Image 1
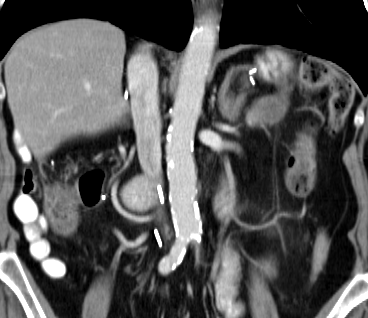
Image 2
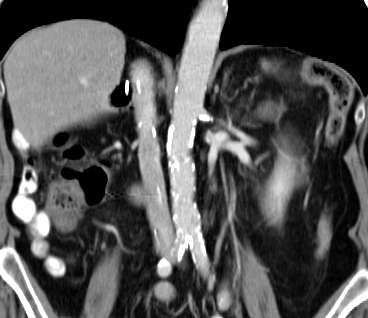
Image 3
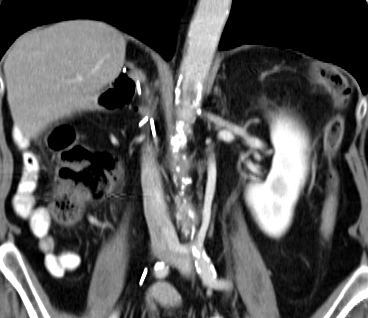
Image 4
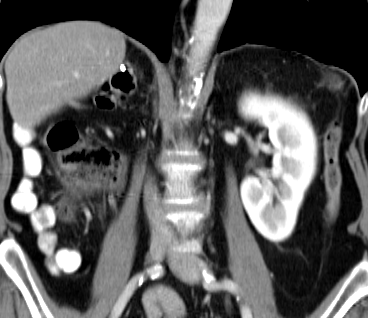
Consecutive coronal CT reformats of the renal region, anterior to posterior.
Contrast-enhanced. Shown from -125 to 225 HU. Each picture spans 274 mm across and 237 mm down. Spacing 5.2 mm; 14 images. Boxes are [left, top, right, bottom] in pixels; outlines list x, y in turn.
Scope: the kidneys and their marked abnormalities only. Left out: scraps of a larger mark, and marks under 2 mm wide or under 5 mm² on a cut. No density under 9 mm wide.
Left kidney: first seen on image 2. Image 2: left kidney [266, 160, 293, 216]. Images 1 to 4: no abnormality recorded.
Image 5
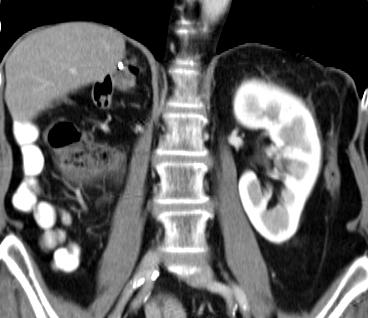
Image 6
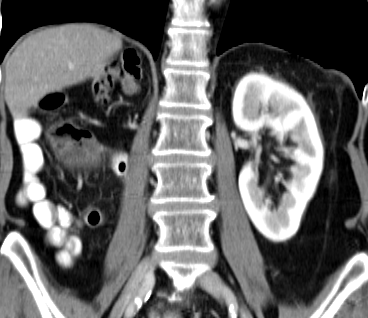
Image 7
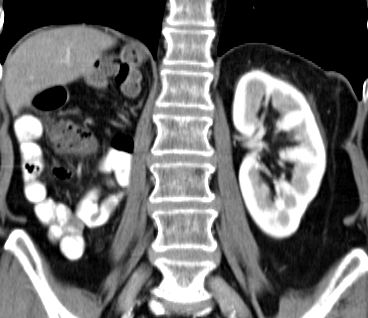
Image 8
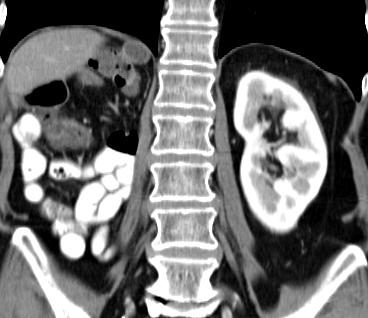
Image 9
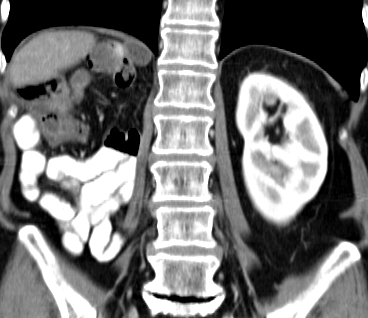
Image 9: left kidney [235, 71, 330, 226]. No abnormality is marked on images 5 to 9.
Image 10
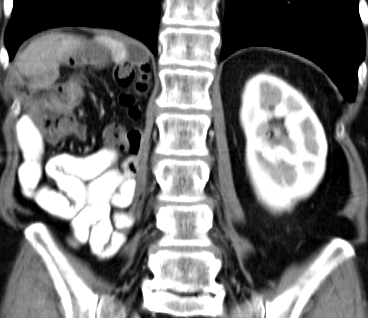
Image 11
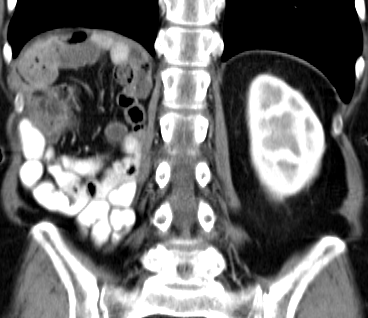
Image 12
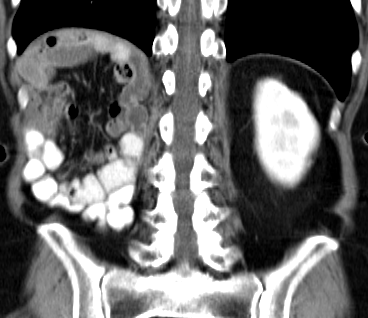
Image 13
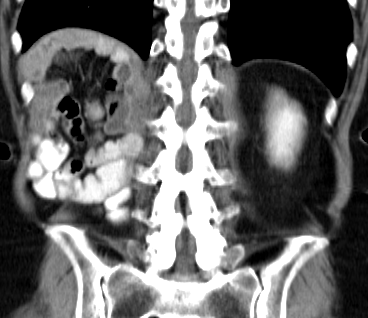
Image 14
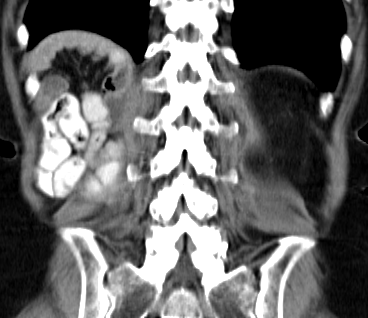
Image 13: left kidney [267, 95, 305, 165]. No abnormality is marked on images 10 to 14. Left kidney: last seen on image 13.
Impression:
The right renal fossa holds no kidney.
The left kidney measures about 13 cm from pole to pole (tissue volume about 220 mL), with no marked abnormalities.